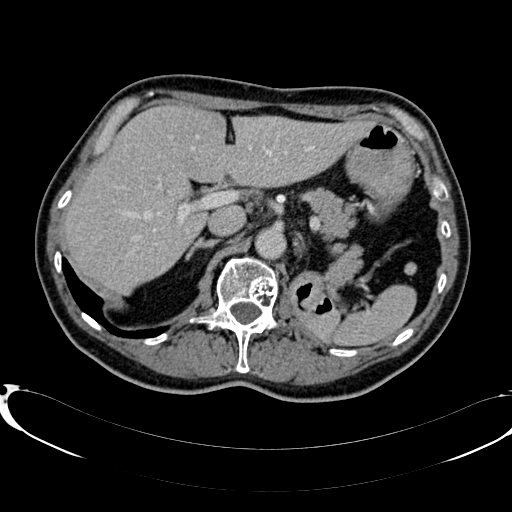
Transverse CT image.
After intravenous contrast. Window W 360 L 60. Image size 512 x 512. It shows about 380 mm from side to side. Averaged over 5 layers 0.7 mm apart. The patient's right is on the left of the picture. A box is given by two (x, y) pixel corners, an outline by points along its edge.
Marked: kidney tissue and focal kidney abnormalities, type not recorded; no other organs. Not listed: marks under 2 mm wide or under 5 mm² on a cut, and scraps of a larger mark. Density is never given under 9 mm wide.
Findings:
The slice lies above the level of the kidney, by less than 3 cm; no kidney tissue is cut.